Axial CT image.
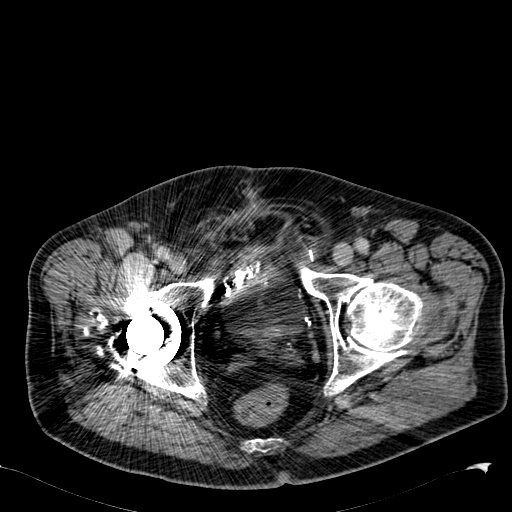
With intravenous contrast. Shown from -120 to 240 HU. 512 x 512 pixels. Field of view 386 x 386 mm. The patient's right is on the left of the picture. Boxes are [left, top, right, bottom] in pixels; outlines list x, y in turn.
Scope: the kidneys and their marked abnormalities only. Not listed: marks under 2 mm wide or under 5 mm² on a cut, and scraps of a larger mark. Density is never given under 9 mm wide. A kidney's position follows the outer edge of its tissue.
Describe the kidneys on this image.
This slice is roughly 14 cm below the level of the kidney and shows no kidney.